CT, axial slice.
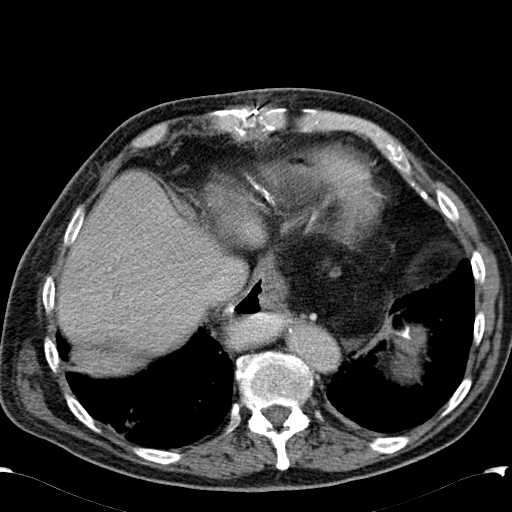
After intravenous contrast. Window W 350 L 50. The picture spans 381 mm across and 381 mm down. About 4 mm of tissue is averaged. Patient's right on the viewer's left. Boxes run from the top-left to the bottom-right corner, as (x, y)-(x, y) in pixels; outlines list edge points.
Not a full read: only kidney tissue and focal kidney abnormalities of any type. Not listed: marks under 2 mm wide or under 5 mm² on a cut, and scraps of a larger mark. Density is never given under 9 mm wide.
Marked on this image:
This slice is roughly 4 cm above the level of the kidneys and shows no kidney.